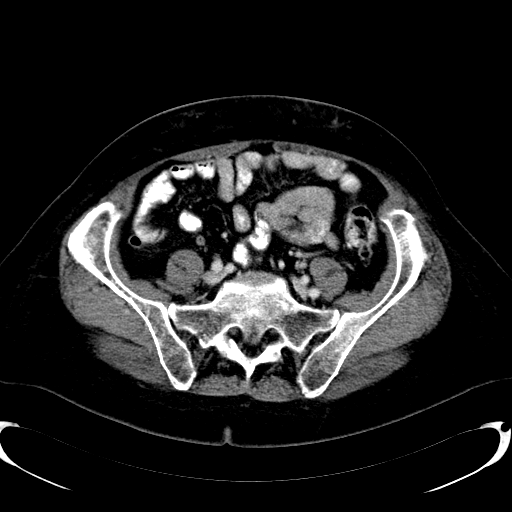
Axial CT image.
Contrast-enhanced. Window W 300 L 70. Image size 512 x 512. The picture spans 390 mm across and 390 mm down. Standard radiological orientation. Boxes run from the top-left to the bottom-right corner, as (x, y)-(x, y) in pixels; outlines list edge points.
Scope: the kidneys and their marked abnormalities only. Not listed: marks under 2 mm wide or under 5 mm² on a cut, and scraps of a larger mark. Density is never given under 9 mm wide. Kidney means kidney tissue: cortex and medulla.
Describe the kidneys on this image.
This slice is roughly 6 cm below the level of the kidney and shows no kidney.